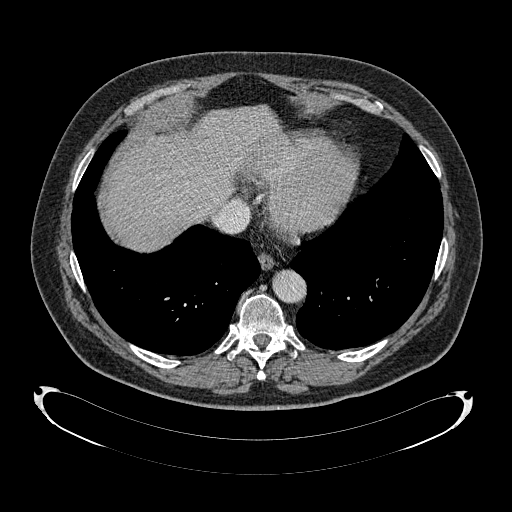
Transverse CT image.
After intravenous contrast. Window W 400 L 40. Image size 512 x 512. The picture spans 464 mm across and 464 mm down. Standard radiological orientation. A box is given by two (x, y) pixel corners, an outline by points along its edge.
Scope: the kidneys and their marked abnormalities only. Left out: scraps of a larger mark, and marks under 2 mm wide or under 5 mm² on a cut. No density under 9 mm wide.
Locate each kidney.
No kidney is on this slice, which lies about 7 cm above the level of the kidneys.
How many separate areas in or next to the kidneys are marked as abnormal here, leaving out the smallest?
None.